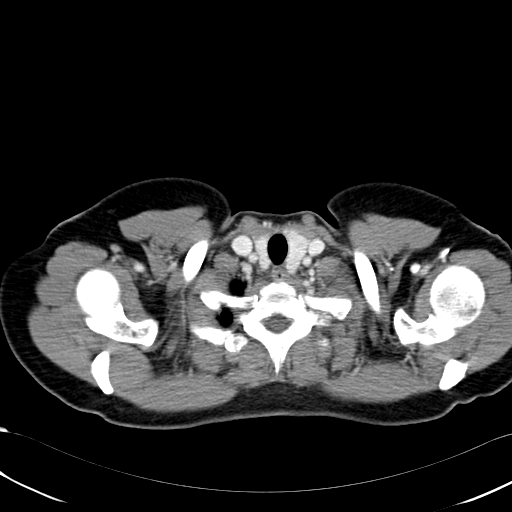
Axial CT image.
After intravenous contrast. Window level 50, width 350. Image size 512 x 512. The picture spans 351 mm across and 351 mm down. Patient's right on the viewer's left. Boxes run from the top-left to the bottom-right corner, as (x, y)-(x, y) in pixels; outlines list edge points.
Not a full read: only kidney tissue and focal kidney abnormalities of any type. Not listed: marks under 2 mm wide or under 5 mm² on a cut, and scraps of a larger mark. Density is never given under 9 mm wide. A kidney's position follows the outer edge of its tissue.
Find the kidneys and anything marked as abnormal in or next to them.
The slice lies above the level of the kidneys, by roughly 23 cm; no kidney tissue is cut.